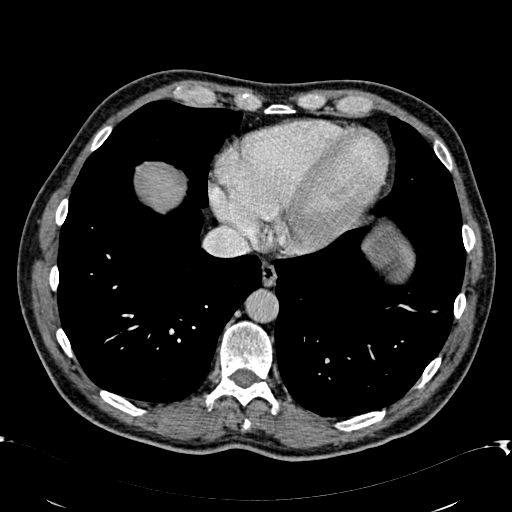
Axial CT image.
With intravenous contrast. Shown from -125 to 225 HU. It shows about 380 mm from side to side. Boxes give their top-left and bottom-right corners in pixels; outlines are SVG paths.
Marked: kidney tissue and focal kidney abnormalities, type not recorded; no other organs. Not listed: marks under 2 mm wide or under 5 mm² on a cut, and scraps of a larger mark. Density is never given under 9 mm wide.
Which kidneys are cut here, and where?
This slice is about 4 cm above the level of the kidneys and shows no kidney.
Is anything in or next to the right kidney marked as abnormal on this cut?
No.
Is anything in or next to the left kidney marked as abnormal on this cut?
No.